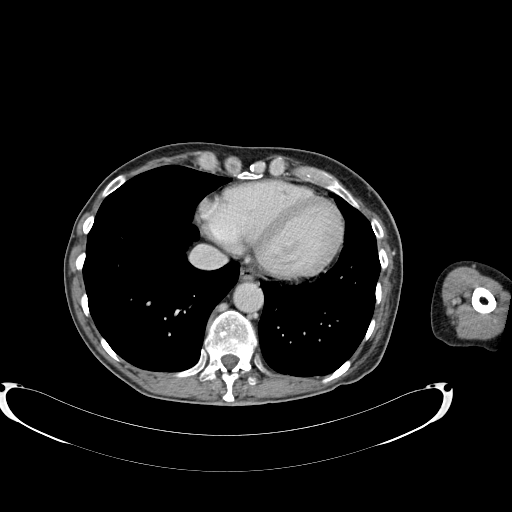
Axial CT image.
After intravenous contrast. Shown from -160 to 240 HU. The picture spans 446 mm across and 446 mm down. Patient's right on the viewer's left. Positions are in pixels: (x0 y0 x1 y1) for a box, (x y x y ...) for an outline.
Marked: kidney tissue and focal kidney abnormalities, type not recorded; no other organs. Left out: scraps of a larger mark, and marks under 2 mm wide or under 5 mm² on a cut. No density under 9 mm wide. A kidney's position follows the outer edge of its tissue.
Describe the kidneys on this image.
The slice lies above the level of the kidneys, by roughly 6 cm; no kidney tissue is cut.